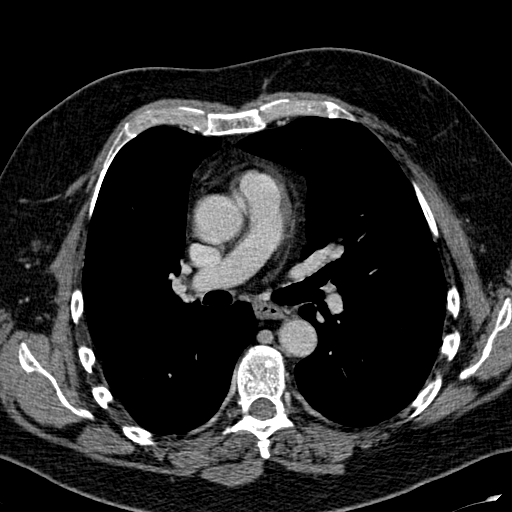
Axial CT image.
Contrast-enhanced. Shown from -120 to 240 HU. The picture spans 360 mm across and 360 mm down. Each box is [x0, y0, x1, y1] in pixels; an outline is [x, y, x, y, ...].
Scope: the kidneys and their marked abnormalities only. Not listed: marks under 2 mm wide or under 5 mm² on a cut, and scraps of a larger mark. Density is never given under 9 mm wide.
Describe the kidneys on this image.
The slice lies above the level of the kidneys, by roughly 15 cm; no kidney tissue is cut.